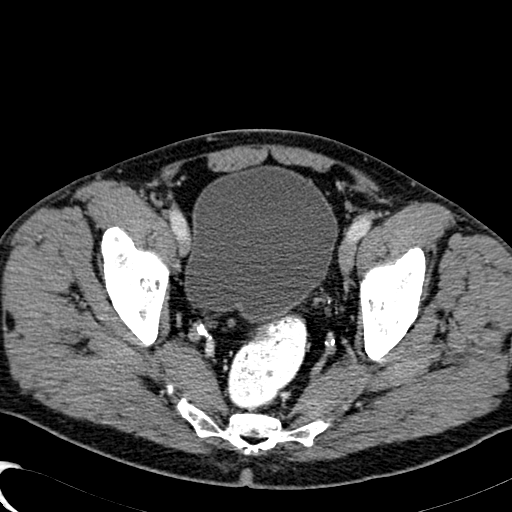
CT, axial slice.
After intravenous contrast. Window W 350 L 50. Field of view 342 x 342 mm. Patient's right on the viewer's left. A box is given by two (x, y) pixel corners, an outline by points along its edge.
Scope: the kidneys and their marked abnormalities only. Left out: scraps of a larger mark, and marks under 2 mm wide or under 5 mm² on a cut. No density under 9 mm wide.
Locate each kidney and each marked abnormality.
This slice is about 12 cm below the level of the kidneys and shows no kidney.